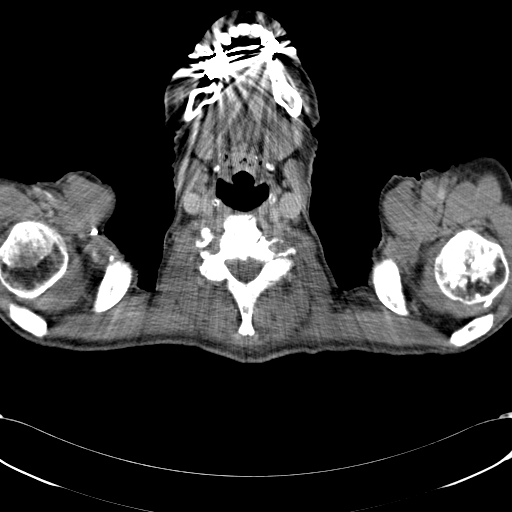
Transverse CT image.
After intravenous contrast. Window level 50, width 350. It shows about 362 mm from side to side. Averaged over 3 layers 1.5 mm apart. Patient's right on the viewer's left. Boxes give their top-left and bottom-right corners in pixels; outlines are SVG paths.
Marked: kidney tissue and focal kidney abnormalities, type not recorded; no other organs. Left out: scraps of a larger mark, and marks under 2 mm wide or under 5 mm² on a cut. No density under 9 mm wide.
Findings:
No kidney is on this slice, which lies about 32 cm above the level of the kidneys.